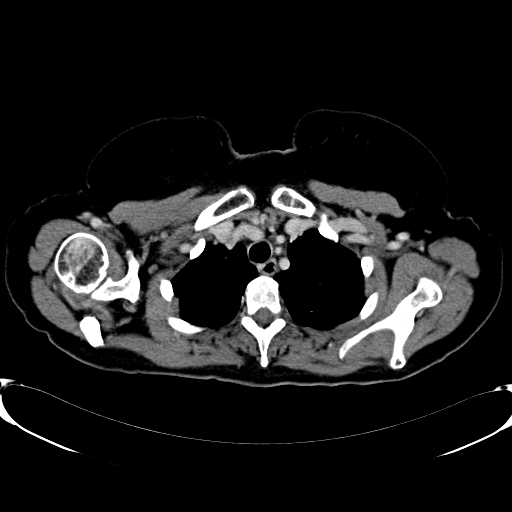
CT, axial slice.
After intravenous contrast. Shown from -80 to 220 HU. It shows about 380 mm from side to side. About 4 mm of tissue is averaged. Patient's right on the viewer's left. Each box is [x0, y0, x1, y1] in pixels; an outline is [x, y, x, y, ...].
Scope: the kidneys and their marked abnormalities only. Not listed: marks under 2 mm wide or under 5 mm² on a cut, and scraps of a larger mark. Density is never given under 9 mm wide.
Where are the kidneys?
No kidney is on this slice, which lies about 18 cm above the level of the kidneys.
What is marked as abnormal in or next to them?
None.